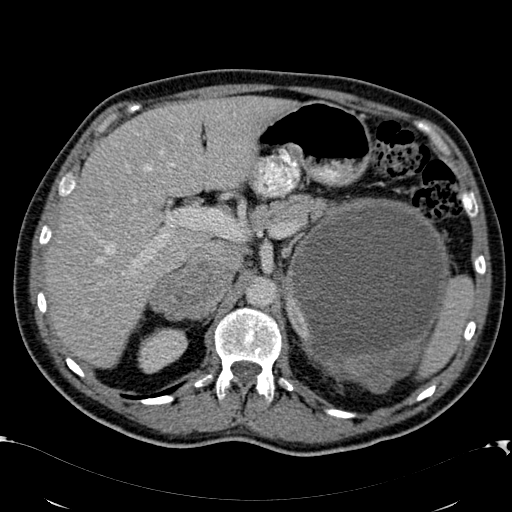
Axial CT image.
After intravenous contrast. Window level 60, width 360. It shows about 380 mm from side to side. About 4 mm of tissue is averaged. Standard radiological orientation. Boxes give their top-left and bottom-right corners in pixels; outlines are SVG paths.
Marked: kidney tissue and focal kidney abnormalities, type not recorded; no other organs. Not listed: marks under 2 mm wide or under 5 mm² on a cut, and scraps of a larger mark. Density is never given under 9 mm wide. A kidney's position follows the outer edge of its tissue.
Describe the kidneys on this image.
Right kidney x1=138 y1=327 x2=188 y2=376, cut through its upper pole. Left kidney tissue: outline M288 284L292 296L305 320L309 346L315 354L323 357H335L363 353L374 350L389 349L403 346L414 341L427 333L422 345L418 350L411 370L391 383L388 388L389 390H386H385L387 391L385 393L373 392L370 388H368L367 385L356 383L329 371L312 356L291 320L287 305Z.
13.0 x 11.5 cm focal lesion of the left kidney, outline M360 201H387L399 203L426 219L433 226L440 235L445 249L447 267L443 291L437 312L431 326L425 334L415 341L404 346L390 349L375 350L364 353L336 357L318 356L314 354L309 347L305 321L291 294L289 286L290 270L301 241L317 224L326 216L337 209L350 203Z; mean about 15 HU, close to water in density.
The right kidney shows no marked focal lesion here.